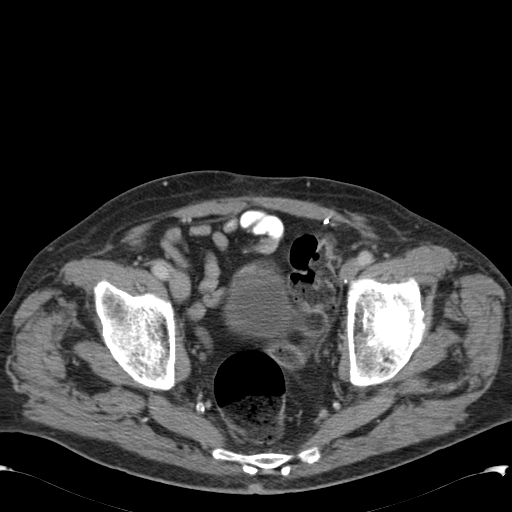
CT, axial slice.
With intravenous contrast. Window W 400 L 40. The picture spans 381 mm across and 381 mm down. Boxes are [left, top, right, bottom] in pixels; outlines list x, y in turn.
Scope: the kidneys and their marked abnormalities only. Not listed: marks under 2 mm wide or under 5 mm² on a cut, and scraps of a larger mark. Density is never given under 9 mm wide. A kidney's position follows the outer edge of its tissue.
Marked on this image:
This slice is roughly 15 cm below the level of the kidneys and shows no kidney.